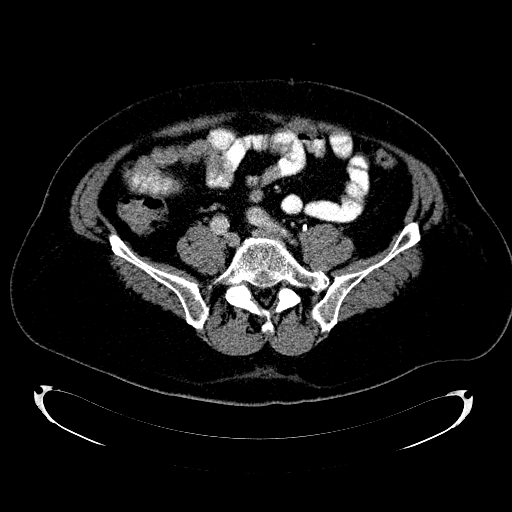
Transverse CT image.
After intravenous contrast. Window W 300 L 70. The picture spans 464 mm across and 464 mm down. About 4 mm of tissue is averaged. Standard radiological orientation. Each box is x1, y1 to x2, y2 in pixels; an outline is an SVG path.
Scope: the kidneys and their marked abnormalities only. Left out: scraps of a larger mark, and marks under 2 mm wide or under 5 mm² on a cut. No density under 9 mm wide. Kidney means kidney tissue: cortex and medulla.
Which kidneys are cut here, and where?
No kidney is on this slice, which lies about 6 cm below the level of the kidneys.
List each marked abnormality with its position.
None.